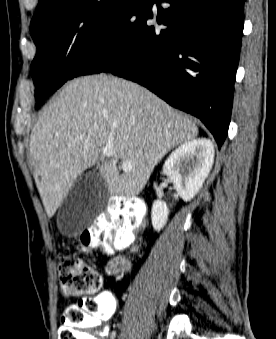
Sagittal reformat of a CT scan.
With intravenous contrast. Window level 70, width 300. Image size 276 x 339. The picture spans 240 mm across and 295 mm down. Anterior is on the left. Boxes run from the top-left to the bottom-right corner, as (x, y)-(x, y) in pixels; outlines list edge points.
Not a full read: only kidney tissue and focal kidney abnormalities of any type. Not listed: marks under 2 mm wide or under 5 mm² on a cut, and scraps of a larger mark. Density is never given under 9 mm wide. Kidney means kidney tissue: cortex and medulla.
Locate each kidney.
Right kidney tissue: in two parts, outline (158, 200) (164, 201) (165, 204) (170, 209) (169, 218) (167, 220) (164, 229) (161, 231) (156, 231) (153, 229) (152, 226) (152, 207) (154, 203) and outline (196, 138) (206, 138) (214, 142) (214, 164) (201, 188) (191, 199) (191, 201) (184, 201) (180, 194) (176, 191) (175, 185) (167, 180) (166, 174) (163, 172) (162, 166) (169, 155) (181, 143).
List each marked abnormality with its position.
No focal lesion is recorded in the right kidney on this cut.